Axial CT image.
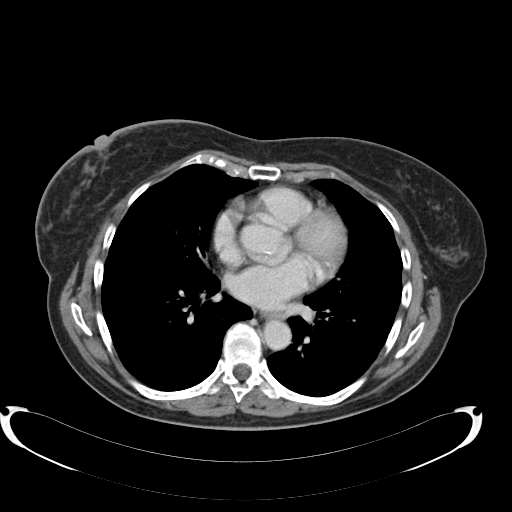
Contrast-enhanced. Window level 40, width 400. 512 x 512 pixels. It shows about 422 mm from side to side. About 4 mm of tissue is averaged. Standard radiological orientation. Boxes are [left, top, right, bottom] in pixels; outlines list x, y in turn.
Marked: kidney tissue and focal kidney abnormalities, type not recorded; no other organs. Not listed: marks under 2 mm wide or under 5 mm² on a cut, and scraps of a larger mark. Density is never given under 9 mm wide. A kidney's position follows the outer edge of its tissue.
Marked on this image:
No kidney is on this slice, which lies about 10 cm above the level of the kidneys.